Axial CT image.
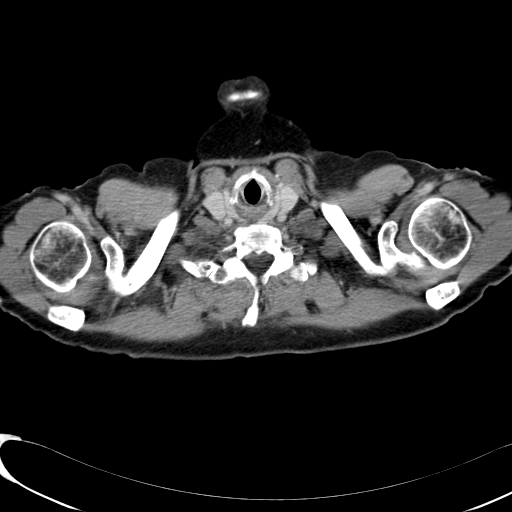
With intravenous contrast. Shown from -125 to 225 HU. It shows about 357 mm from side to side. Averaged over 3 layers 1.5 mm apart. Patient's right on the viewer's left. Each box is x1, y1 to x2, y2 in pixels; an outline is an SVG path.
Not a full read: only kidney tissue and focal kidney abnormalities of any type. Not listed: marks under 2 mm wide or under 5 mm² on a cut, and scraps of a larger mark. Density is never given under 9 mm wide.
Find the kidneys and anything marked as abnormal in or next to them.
The slice lies above the level of the kidneys, by roughly 27 cm; no kidney tissue is cut.